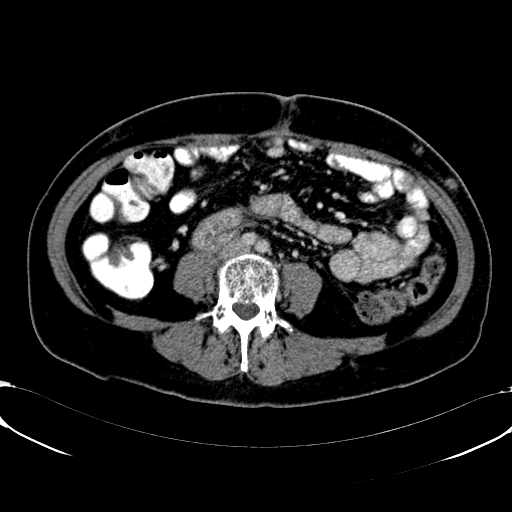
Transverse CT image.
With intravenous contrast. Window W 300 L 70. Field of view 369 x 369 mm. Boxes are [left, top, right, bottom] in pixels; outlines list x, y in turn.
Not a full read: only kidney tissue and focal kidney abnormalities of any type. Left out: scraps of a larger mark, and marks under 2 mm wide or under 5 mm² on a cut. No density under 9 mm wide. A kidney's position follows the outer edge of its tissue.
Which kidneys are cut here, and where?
The slice lies below the level of the kidneys, by less than 3 cm; no kidney tissue is cut.
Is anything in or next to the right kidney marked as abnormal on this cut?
No.
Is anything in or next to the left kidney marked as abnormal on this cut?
No.